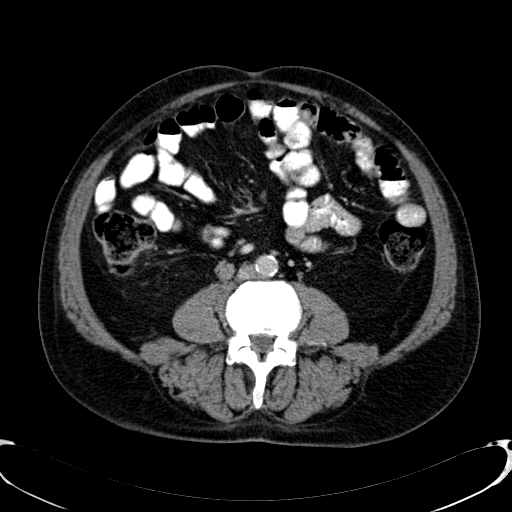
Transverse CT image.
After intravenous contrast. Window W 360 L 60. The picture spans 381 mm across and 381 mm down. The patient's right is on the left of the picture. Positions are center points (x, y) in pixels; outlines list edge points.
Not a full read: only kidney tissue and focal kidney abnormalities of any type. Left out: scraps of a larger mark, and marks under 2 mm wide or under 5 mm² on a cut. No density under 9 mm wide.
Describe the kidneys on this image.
This slice is less than 3 cm below the level of the kidneys and shows no kidney.